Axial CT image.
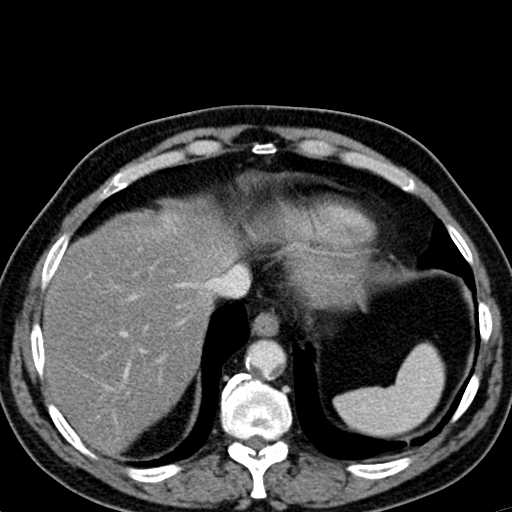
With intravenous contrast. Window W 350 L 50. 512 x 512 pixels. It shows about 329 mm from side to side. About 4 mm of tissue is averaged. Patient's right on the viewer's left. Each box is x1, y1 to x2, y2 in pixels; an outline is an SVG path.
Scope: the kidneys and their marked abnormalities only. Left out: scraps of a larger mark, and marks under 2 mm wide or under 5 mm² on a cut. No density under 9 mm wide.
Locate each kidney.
No kidney is on this slice, which lies roughly 3 cm above the level of the kidneys.
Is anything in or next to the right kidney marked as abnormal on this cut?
No.
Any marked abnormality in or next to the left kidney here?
No.